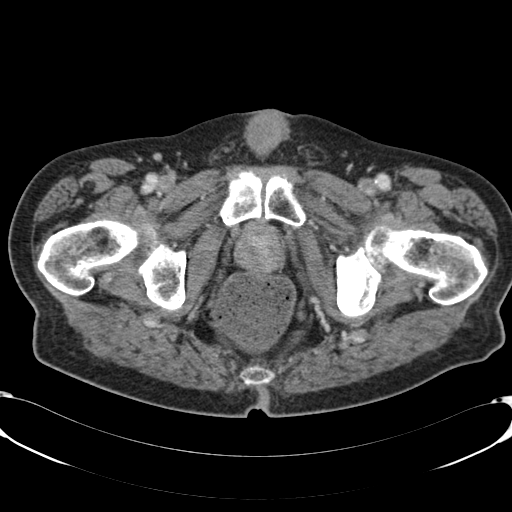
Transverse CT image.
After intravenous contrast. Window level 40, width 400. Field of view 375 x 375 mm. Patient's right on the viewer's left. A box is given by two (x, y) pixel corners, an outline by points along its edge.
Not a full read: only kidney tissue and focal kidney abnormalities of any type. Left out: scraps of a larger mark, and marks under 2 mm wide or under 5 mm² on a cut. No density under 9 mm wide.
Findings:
This slice is about 20 cm below the level of the kidneys and shows no kidney.